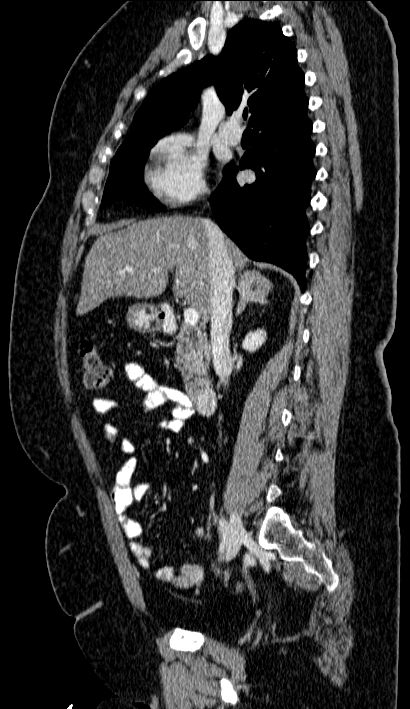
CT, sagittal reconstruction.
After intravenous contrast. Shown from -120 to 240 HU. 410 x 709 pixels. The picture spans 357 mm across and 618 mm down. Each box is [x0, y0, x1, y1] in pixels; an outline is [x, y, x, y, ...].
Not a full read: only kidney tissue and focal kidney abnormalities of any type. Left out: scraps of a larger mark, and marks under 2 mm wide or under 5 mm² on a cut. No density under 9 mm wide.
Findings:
Right kidney [241, 327, 268, 355].
The right kidney shows no marked focal lesion here.